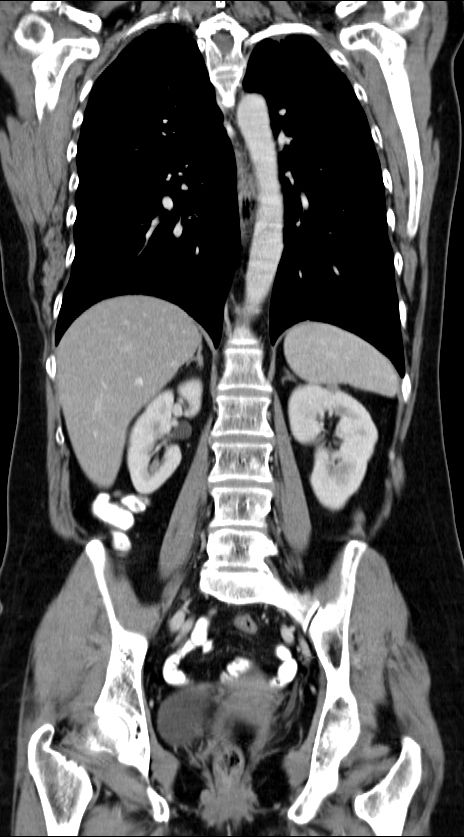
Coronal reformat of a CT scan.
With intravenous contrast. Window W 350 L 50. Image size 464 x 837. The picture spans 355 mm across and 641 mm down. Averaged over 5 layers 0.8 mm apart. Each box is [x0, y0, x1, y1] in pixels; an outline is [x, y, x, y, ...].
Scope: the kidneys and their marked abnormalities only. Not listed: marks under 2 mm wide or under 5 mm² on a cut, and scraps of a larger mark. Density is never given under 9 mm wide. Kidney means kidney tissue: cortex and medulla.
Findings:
Right kidney tissue: in two parts, outline [166, 391, 171, 391, 174, 397, 171, 413, 171, 430, 170, 434, 160, 440, 153, 448, 150, 458, 150, 464, 152, 466, 156, 462, 160, 463, 165, 456, 167, 449, 173, 445, 179, 446, 182, 453, 182, 458, 179, 465, 170, 477, 158, 490, 152, 494, 143, 495, 138, 493, 134, 487, 128, 467, 128, 450, 129, 442, 131, 439, 131, 433, 134, 424, 142, 415, 149, 404, 160, 394] and outline [192, 380, 198, 380, 201, 383, 200, 407, 196, 413, 193, 413, 191, 411, 191, 409, 186, 401, 184, 399, 180, 398, 179, 394, 180, 386, 184, 383, 189, 382]. Left kidney tissue: outline [308, 385, 320, 386, 324, 388, 329, 388, 334, 385, 340, 390, 344, 390, 346, 394, 349, 394, 367, 410, 375, 423, 378, 432, 378, 438, 374, 452, 368, 462, 366, 472, 358, 490, 350, 497, 341, 508, 335, 510, 323, 505, 320, 502, 312, 487, 311, 474, 315, 462, 317, 447, 319, 445, 324, 445, 330, 451, 335, 451, 340, 446, 341, 439, 338, 434, 338, 423, 340, 421, 339, 419, 335, 415, 325, 415, 321, 421, 323, 423, 323, 432, 318, 443, 299, 442, 294, 437, 291, 431, 289, 420, 290, 398, 296, 389].
No focal abnormality is marked in either kidney on this image.